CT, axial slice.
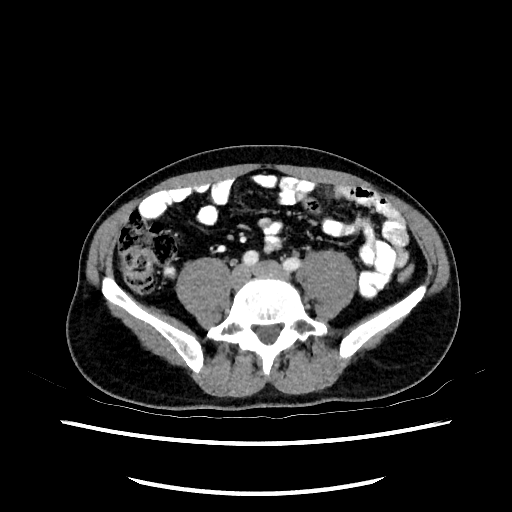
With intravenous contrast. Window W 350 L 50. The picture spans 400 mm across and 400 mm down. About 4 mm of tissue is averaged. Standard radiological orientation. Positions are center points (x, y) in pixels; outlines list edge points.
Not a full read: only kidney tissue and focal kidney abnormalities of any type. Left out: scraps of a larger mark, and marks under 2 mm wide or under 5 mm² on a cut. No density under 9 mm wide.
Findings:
This slice is about 5 cm below the level of the kidneys and shows no kidney.